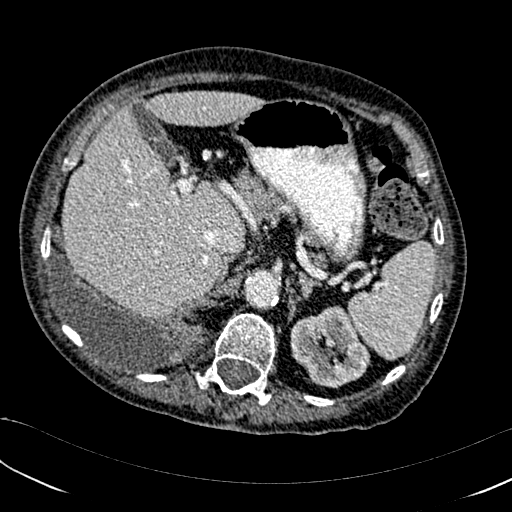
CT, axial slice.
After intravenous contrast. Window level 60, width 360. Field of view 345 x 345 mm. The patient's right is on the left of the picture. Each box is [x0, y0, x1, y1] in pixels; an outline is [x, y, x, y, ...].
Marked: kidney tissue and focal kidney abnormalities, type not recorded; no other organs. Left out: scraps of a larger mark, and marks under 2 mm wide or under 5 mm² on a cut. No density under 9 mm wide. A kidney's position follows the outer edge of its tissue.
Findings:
The right renal fossa holds no kidney. Left kidney tissue: outline [328, 307, 340, 307, 346, 312, 347, 319, 350, 321, 362, 345, 367, 349, 368, 354, 370, 355, 370, 365, 368, 366, 367, 371, 364, 373, 364, 375, 362, 377, 357, 378, 356, 380, 348, 381, 347, 383, 338, 386, 338, 388, 329, 388, 328, 386, 322, 386, 320, 384, 315, 383, 310, 378, 307, 369, 303, 365, 298, 364, 297, 360, 292, 355, 291, 349, 291, 332, 295, 324, 297, 322, 302, 321, 303, 319, 317, 316, 319, 313, 323, 312], cut through its upper third.
[{"finding": "focal abnormality", "kidney": "left", "notes": "under 5 mm on this cut", "location": "[337, 321, 344, 328]"}]